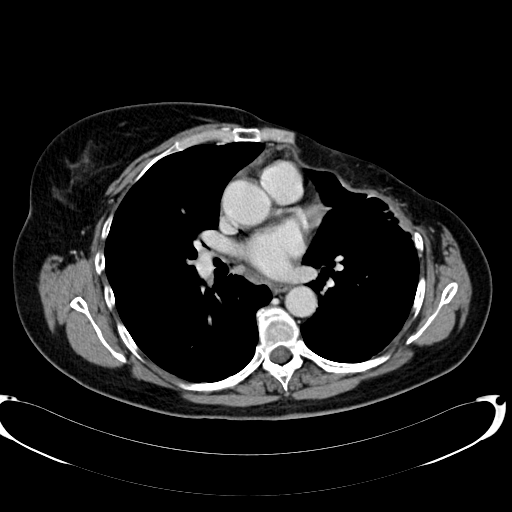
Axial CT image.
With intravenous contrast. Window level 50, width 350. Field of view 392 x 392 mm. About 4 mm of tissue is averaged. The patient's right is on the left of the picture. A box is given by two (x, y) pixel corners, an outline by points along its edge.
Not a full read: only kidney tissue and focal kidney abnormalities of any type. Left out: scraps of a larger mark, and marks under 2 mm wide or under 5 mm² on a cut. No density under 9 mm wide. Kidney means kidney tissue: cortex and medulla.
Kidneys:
The slice lies above the level of the kidneys, by about 14 cm; no kidney tissue is cut.